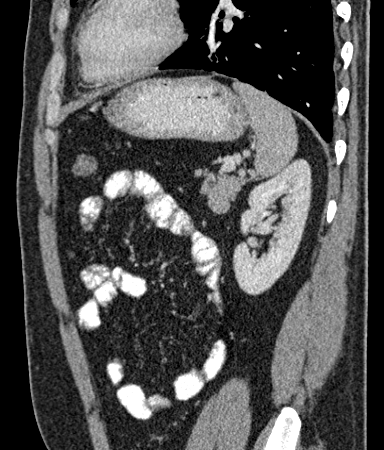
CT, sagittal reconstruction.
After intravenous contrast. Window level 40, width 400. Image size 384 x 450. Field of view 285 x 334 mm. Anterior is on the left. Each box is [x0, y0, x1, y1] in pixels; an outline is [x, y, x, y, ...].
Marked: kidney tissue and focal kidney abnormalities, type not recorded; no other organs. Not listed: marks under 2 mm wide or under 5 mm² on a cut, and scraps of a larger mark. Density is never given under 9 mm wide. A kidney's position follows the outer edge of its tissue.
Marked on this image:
Left kidney tissue: outline [299, 159, 305, 161, 310, 168, 312, 176, 312, 193, 302, 237, 298, 244, 297, 251, 284, 273, 275, 283, 271, 285, 268, 289, 258, 294, 247, 293, 240, 286, 233, 268, 234, 250, 240, 243, 244, 242, 248, 245, 257, 260, 263, 257, 269, 251, 272, 241, 276, 237, 282, 222, 285, 202, 282, 198, 277, 199, 272, 206, 272, 212, 262, 219, 253, 221, 248, 232, 244, 233, 241, 221, 244, 212, 250, 206, 250, 193, 253, 189, 263, 184, 267, 180, 278, 176].
No focal abnormality is marked in the left kidney on this image.